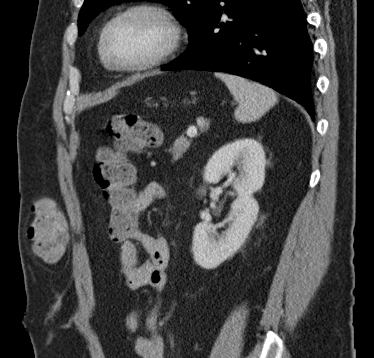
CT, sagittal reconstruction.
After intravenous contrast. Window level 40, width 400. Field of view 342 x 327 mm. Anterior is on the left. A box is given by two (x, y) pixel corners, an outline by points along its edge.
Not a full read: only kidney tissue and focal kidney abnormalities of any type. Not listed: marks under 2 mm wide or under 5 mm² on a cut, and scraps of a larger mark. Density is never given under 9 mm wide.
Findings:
The left renal parenchyma is at (190, 136)-(268, 271).
No lesion is recorded in the left kidney on this cut.